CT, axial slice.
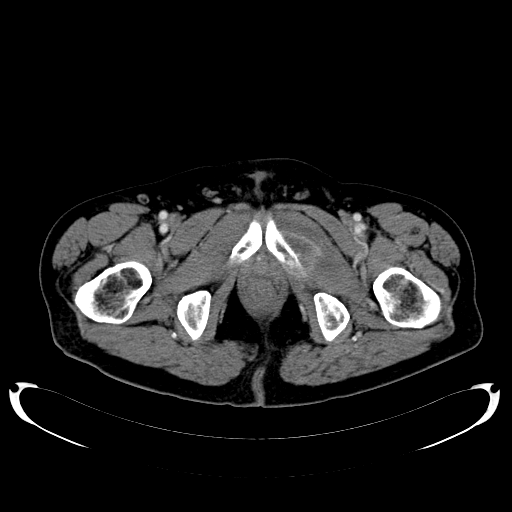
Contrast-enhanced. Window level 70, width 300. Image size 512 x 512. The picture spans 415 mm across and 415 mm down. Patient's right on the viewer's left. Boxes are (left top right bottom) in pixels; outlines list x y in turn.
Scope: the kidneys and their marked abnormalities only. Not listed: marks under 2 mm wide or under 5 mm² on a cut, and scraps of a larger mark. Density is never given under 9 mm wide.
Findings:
This slice is about 22 cm below the level of the kidneys and shows no kidney.